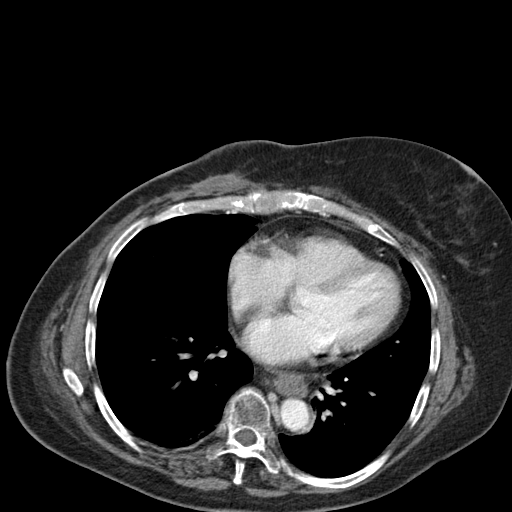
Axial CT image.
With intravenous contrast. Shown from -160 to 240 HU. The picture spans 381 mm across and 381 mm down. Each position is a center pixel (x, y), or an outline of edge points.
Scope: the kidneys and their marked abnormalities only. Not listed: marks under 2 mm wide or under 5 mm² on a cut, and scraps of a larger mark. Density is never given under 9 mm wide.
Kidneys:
No kidney is on this slice, which lies about 7 cm above the level of the kidneys.